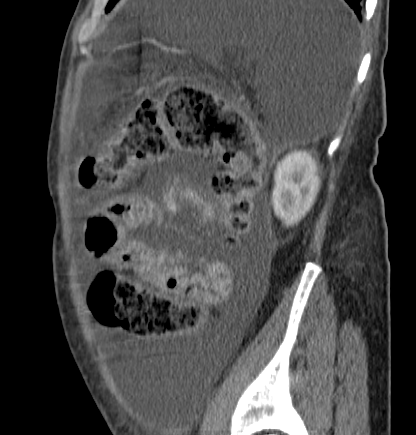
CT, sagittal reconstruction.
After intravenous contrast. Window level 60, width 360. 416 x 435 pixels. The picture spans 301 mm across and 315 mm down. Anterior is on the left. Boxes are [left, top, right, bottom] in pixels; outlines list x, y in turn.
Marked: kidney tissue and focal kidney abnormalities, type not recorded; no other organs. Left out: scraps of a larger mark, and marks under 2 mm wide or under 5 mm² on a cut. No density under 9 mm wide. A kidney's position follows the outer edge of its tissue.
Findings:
Left kidney tissue: [271, 151, 322, 225].
No abnormality is recorded in the left kidney on this cut.